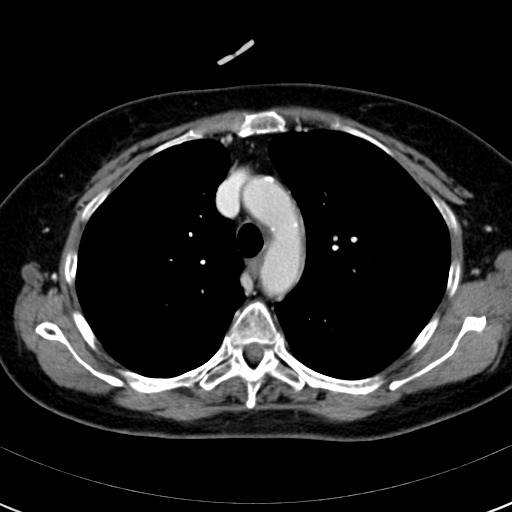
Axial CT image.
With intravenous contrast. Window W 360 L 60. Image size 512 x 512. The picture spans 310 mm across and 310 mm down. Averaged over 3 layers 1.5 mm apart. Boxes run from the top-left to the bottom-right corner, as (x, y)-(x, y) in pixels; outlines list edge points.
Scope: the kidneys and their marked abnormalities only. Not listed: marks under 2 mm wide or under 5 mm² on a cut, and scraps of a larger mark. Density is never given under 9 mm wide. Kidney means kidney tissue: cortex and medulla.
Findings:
This slice is about 17 cm above the level of the kidneys and shows no kidney.